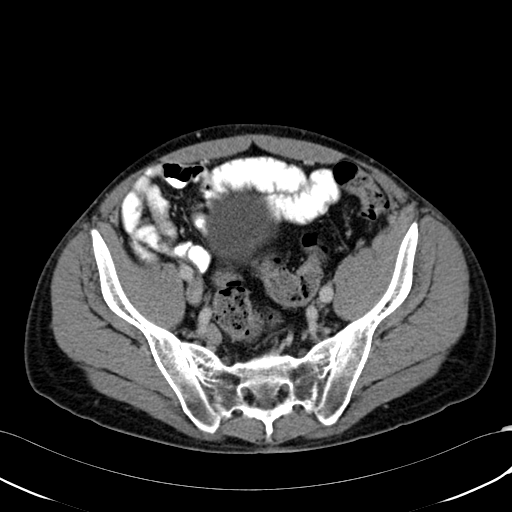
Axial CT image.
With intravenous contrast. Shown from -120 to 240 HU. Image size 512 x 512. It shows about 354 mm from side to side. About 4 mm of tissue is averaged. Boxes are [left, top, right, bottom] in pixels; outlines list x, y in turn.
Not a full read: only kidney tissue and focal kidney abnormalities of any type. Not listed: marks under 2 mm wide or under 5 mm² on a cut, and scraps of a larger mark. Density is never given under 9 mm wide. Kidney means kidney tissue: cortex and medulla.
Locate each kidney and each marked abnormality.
No kidney is on this slice, which lies roughly 9 cm below the level of the kidneys.